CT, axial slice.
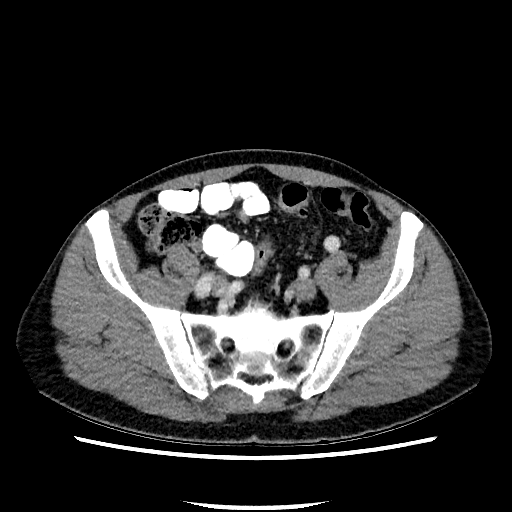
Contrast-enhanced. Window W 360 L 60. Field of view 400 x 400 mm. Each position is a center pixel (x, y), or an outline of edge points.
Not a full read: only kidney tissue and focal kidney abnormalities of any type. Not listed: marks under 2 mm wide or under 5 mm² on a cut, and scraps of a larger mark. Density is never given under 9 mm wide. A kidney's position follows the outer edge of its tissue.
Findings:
No kidney is on this slice, which lies about 11 cm below the level of the kidneys.